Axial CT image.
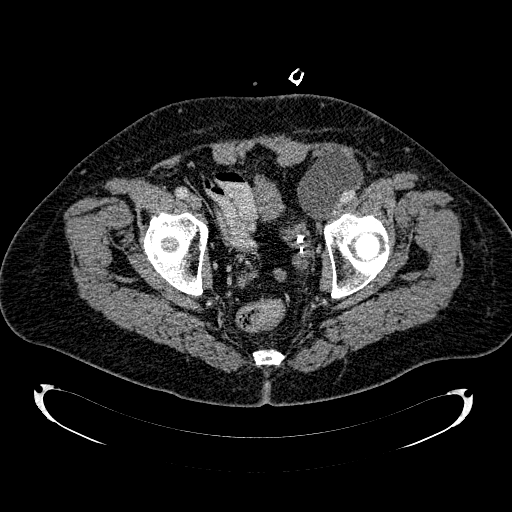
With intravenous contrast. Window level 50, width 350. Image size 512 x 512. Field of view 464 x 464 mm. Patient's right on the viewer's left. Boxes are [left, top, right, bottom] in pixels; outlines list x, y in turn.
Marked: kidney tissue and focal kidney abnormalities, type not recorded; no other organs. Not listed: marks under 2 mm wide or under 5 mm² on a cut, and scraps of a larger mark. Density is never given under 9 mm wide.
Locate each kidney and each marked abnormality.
No kidney is on this slice, which lies roughly 17 cm below the level of the kidneys.